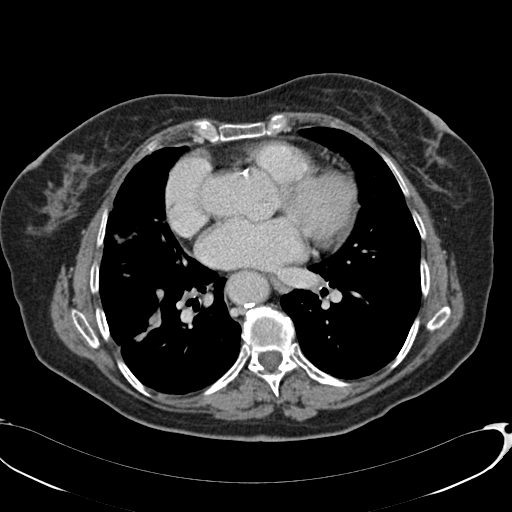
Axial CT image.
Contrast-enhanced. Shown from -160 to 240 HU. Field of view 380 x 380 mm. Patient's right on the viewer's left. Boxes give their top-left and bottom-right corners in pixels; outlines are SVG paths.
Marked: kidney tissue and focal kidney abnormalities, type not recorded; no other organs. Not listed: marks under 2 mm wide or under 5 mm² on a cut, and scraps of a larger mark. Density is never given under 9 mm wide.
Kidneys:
This slice is roughly 11 cm above the level of the kidneys and shows no kidney.